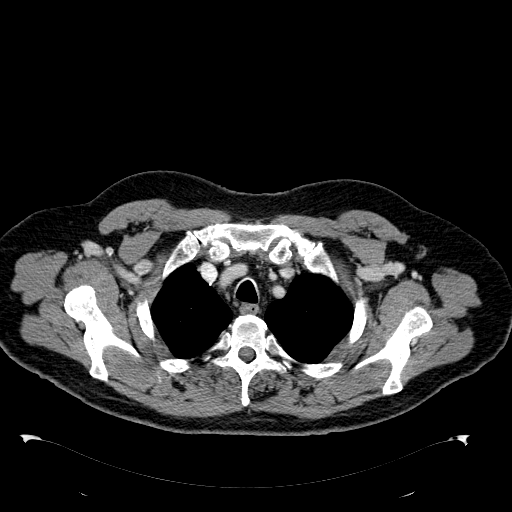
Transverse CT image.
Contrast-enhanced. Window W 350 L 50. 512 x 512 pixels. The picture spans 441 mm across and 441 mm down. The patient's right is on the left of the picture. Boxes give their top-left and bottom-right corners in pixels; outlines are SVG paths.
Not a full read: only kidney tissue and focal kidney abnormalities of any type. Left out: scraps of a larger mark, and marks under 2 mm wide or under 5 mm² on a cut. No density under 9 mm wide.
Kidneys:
This slice is about 21 cm above the level of the kidneys and shows no kidney.